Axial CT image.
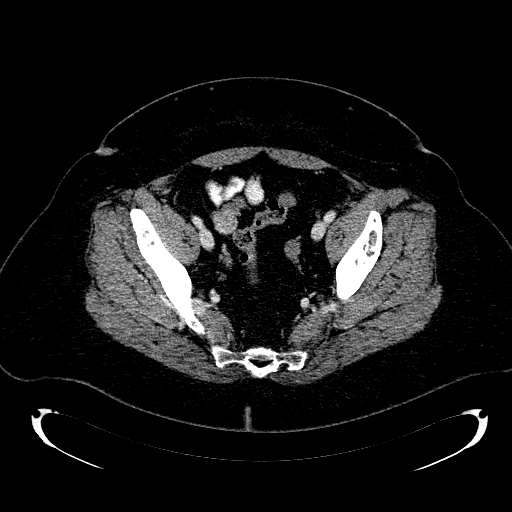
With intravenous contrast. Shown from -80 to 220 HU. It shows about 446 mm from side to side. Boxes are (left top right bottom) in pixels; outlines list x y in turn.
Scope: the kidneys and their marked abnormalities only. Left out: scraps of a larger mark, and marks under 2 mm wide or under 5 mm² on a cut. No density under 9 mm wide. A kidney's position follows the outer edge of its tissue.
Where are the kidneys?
The slice lies below the level of the kidneys, by about 11 cm; no kidney tissue is cut.
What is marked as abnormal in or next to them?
None.